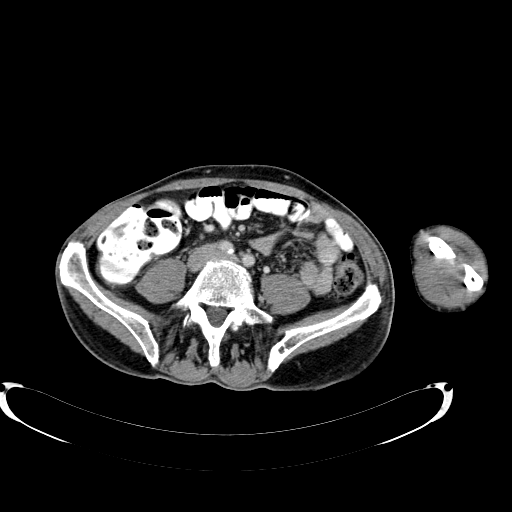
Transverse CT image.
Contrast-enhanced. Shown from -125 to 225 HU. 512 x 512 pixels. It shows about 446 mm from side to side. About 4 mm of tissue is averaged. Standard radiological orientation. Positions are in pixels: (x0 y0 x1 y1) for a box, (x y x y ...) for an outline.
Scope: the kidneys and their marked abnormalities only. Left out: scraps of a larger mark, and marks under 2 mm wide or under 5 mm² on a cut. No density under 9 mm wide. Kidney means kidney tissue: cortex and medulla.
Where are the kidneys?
This slice is about 3 cm below the level of the kidneys and shows no kidney.
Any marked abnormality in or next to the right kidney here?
No.
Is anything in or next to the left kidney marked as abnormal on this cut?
No.